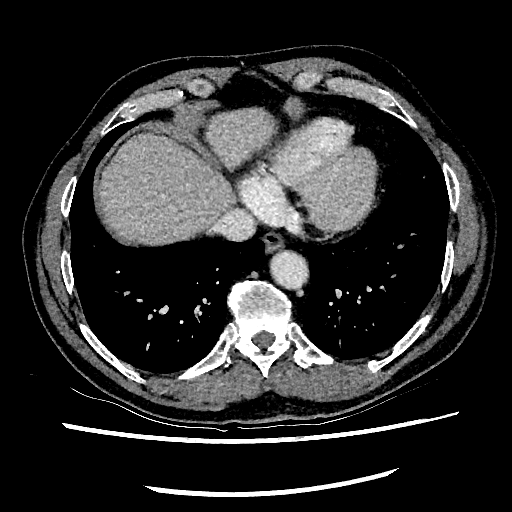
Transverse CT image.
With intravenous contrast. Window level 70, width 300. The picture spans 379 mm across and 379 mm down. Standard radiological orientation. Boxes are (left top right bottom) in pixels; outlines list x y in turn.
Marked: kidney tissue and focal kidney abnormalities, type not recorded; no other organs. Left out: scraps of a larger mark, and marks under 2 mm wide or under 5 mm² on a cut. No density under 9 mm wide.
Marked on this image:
This slice is about 8 cm above the level of the kidneys and shows no kidney.